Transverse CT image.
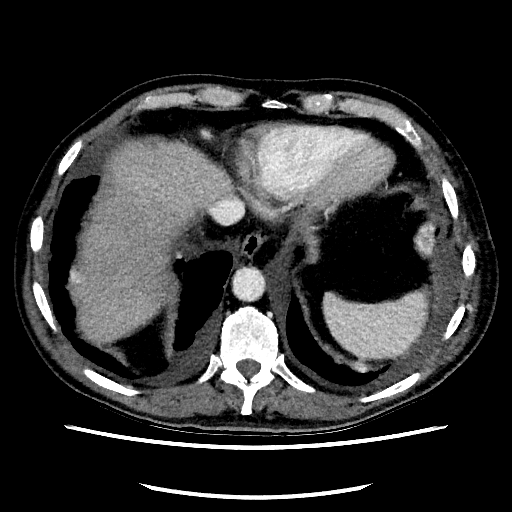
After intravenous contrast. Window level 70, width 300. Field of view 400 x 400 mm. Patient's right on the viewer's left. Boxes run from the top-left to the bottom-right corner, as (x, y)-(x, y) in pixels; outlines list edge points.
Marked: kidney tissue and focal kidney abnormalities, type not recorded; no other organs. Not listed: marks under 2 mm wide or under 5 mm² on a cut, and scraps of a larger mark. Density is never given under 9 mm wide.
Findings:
No kidney is on this slice, which lies about 3 cm above the level of the kidneys.